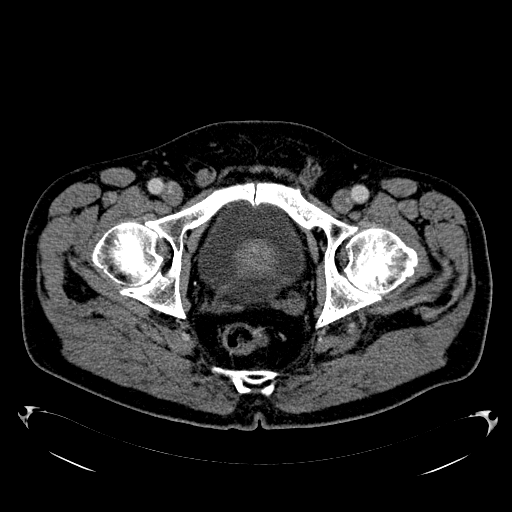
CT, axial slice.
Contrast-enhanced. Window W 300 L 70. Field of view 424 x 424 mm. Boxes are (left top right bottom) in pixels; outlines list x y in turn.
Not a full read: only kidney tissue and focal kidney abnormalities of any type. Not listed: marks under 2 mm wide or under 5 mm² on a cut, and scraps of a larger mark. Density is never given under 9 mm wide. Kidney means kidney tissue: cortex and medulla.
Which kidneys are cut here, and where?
No kidney is on this slice, which lies roughly 18 cm below the level of the kidney.
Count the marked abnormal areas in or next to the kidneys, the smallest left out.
None.